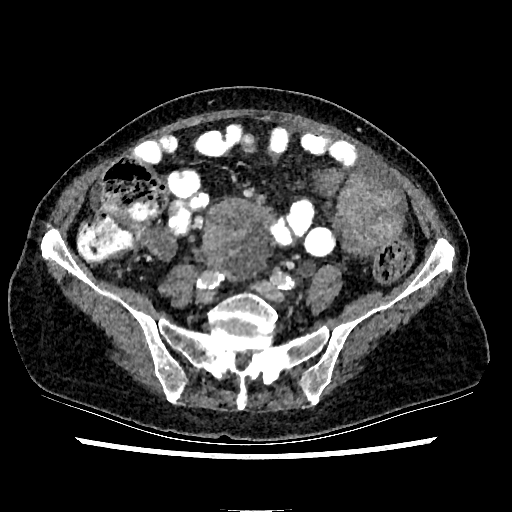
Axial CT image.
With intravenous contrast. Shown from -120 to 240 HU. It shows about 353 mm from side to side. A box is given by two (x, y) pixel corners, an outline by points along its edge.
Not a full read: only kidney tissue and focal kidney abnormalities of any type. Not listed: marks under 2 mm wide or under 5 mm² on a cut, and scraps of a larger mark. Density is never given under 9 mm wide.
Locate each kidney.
This slice is roughly 5 cm below the level of the kidneys and shows no kidney.
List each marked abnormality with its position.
None.